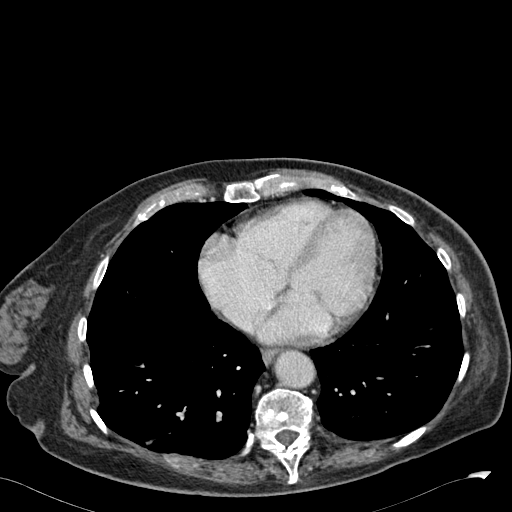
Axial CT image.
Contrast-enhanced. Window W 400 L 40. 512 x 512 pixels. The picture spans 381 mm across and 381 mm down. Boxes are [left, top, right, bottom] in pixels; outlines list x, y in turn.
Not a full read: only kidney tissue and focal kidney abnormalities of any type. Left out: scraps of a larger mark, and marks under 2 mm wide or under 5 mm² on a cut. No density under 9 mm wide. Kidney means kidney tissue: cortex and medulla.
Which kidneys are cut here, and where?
The slice lies above the level of the kidneys, by roughly 5 cm; no kidney tissue is cut.
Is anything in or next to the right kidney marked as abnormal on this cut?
No.
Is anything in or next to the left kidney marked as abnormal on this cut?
No.